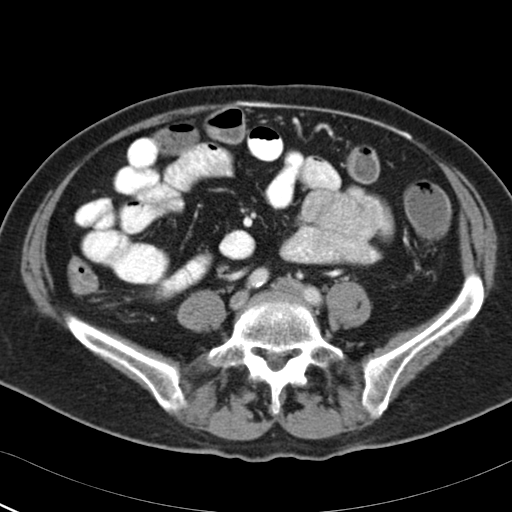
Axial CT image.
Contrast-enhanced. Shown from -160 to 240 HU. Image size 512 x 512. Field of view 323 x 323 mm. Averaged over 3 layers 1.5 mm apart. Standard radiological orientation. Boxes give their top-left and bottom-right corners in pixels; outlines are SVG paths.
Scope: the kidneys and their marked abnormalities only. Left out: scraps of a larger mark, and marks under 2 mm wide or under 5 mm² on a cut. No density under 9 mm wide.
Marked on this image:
This slice is about 4 cm below the level of the kidneys and shows no kidney.